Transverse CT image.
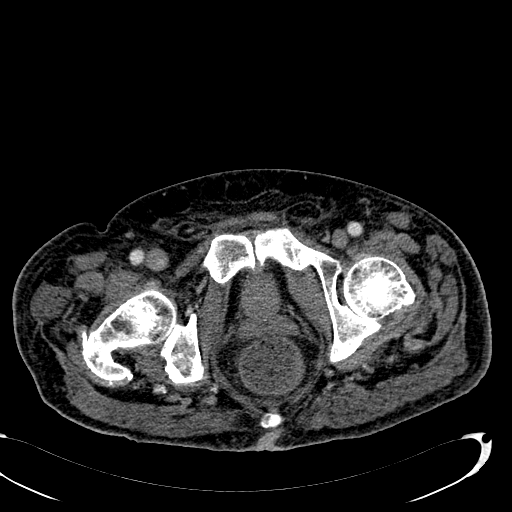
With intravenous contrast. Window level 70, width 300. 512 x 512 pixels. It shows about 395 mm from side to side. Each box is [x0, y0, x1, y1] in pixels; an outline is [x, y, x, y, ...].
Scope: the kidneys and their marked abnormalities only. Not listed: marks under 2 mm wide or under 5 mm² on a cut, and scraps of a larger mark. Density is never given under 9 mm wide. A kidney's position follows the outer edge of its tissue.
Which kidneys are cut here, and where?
This slice is roughly 14 cm below the level of the kidneys and shows no kidney.
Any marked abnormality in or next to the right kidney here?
No.
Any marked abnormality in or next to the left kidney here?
No.